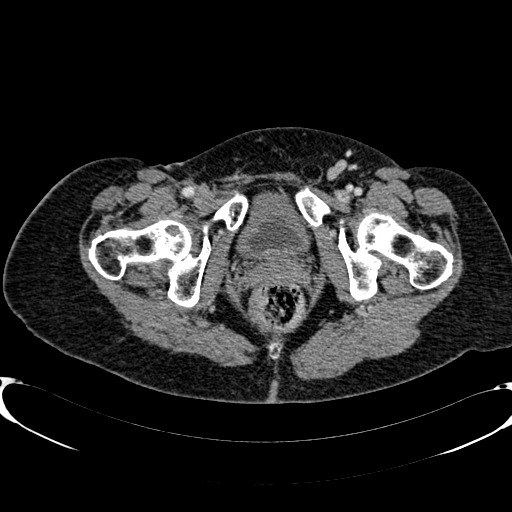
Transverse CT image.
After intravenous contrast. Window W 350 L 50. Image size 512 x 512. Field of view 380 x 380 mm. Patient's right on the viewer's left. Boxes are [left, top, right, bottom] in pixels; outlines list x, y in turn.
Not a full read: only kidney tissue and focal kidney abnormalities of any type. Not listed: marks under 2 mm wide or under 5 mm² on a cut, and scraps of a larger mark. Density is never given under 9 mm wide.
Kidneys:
This slice is roughly 17 cm below the level of the kidneys and shows no kidney.